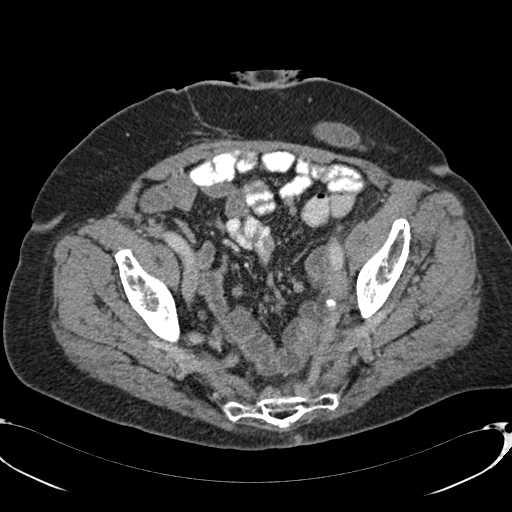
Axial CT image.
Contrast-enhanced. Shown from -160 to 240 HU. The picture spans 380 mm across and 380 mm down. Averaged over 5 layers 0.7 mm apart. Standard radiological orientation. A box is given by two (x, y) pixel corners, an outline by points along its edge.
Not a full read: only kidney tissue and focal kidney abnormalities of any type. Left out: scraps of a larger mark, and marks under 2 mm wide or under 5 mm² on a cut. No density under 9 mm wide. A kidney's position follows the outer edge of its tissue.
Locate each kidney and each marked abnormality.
This slice is roughly 8 cm below the level of the kidneys and shows no kidney.